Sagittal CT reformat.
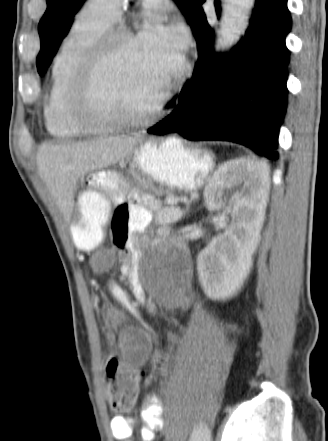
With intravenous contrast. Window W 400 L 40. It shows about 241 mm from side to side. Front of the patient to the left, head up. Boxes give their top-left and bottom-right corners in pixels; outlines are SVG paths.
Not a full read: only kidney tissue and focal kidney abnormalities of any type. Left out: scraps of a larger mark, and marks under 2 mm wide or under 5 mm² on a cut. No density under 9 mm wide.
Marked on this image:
Left kidney tissue: x1=195 y1=153 x2=272 y2=302.
The left kidney shows no marked focal abnormality here.